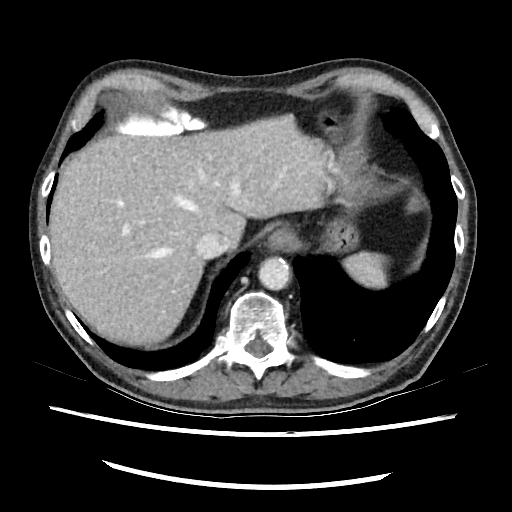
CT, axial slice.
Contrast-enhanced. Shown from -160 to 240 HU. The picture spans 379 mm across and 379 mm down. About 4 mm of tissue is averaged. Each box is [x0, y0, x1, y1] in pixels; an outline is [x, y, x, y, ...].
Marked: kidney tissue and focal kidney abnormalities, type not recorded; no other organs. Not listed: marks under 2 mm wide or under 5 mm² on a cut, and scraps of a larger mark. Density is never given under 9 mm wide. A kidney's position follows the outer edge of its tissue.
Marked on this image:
This slice is roughly 4 cm above the level of the kidneys and shows no kidney.